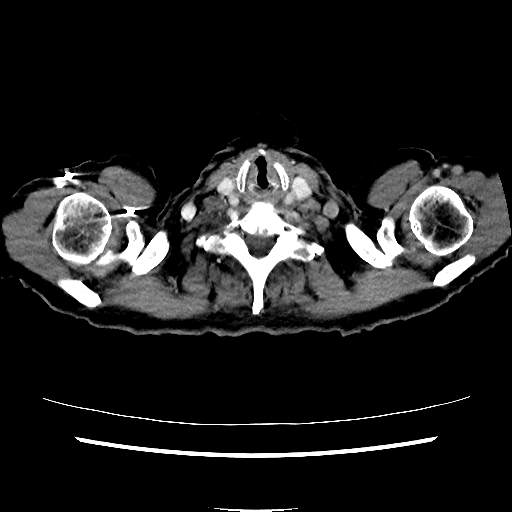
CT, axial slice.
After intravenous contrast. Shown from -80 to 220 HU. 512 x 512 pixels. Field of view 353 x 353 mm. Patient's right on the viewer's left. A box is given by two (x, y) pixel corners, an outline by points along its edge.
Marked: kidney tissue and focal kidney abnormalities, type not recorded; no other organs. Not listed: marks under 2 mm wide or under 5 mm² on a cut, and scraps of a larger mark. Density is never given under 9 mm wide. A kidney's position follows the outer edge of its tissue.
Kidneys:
No kidney is on this slice, which lies about 26 cm above the level of the kidneys.